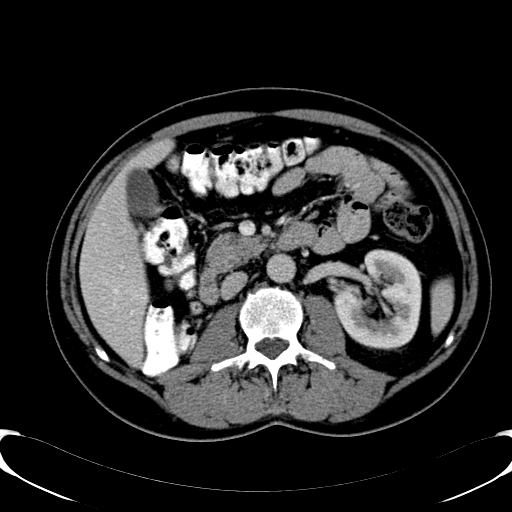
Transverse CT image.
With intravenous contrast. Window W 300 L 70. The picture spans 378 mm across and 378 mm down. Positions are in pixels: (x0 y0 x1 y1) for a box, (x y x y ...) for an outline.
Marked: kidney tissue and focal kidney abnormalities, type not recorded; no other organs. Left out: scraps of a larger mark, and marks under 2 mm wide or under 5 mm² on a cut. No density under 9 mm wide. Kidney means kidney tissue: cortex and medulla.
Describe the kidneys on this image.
The right kidney is absent. Left kidney tissue: outline (375 249 383 249 384 251 396 252 399 255 406 257 416 267 420 275 421 306 419 325 417 326 416 333 414 334 413 339 408 344 403 345 400 348 375 348 368 347 367 345 359 343 353 337 348 335 343 323 340 321 335 306 336 294 344 290 352 290 355 293 359 294 366 302 366 313 373 320 386 320 387 318 390 318 394 315 393 306 383 298 383 285 381 283 375 282 374 279 371 278 368 274 366 266 364 265 364 257 368 252 374 251), at the level of its middle third.